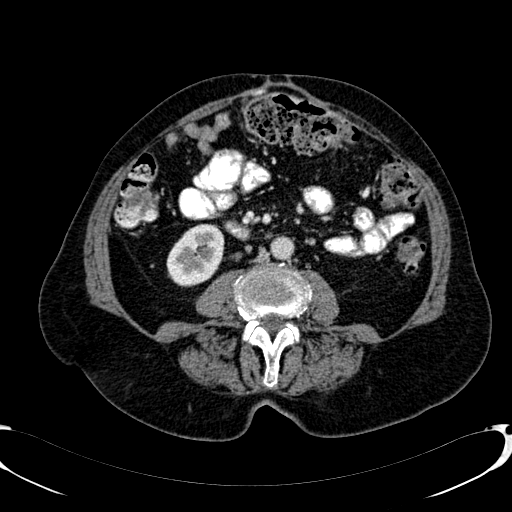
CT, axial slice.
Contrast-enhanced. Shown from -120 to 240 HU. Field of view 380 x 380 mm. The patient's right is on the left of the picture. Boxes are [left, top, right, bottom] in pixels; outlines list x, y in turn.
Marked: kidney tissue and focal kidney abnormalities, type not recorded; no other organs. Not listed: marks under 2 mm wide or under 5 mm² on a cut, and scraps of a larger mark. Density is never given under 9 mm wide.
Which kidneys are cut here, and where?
Right kidney [166, 222, 225, 287]; the slice crosses its lower third. The left kidney ends at about this level.
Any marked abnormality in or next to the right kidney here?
No. No focal abnormality is marked in the right kidney on this image.
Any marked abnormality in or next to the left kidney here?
No.